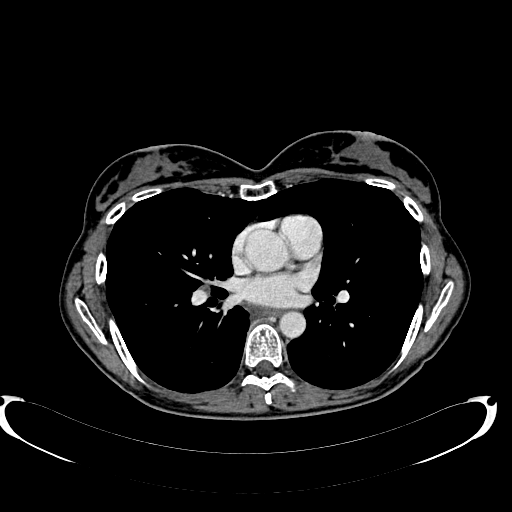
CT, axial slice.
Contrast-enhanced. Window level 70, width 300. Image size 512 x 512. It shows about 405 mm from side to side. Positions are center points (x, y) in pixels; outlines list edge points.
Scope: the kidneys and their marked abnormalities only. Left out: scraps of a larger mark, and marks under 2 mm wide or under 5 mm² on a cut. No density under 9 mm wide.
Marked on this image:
No kidney is on this slice, which lies about 13 cm above the level of the kidney.